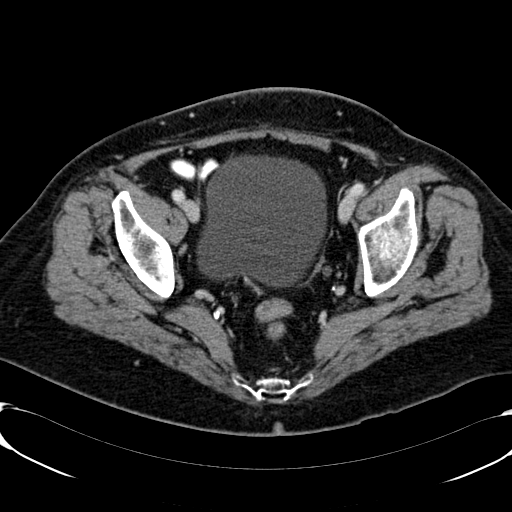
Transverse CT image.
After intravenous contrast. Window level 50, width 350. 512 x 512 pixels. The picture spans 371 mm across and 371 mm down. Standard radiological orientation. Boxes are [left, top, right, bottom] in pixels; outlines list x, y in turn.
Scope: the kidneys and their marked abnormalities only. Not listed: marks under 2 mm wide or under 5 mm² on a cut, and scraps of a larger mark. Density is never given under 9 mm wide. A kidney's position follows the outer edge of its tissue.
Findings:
No kidney is on this slice, which lies roughly 12 cm below the level of the kidneys.